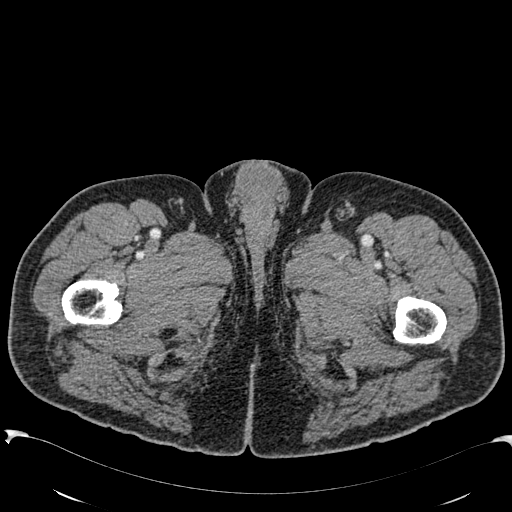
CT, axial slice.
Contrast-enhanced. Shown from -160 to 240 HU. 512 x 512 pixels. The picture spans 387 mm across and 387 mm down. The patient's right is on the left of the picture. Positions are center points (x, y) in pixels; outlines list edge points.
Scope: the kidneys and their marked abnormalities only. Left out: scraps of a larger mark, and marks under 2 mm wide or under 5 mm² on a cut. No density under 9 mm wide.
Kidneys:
The slice lies below the level of the kidneys, by roughly 26 cm; no kidney tissue is cut.